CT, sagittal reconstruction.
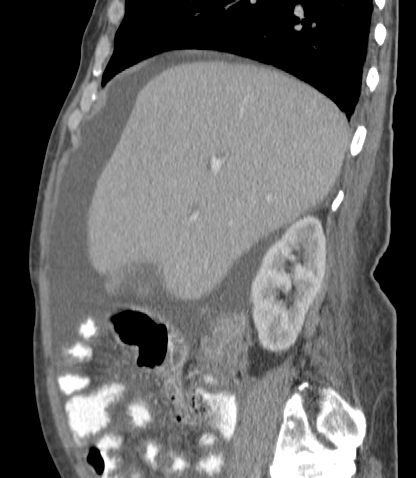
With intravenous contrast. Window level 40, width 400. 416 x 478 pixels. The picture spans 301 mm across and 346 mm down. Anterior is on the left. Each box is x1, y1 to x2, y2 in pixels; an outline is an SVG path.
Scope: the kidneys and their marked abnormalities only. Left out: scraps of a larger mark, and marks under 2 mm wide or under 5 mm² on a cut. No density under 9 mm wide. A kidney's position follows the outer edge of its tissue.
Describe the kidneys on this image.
Right kidney tissue: outline M306 215H315L321 220V224L323 227L325 239V273L323 293L321 295V300L315 304L308 312L305 319V323L294 345L284 352L277 354L273 352H268L262 347L260 343L254 321L253 303L251 295L252 282L260 268L267 249L283 234L291 224Z.
No abnormality is recorded in the right kidney on this cut.